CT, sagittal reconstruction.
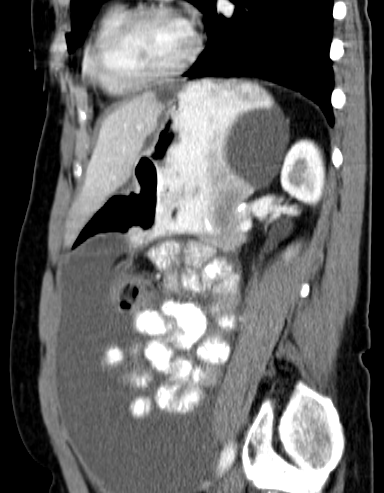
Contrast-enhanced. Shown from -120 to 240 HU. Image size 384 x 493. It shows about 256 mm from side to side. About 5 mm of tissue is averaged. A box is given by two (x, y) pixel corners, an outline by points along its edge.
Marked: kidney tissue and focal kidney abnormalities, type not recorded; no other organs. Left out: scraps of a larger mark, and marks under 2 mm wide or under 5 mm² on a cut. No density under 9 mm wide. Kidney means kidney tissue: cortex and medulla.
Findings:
Left kidney (279, 138)-(326, 206).
The left kidney shows no marked abnormality here.